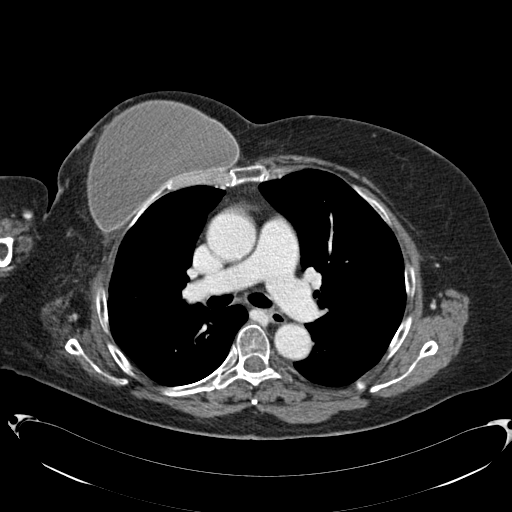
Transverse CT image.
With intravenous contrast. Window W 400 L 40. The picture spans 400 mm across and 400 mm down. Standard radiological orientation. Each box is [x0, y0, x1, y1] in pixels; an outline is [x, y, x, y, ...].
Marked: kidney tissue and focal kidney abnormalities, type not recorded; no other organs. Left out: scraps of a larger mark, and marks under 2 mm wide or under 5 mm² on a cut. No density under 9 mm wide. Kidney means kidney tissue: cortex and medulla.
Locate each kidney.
No kidney is on this slice, which lies about 16 cm above the level of the kidneys.
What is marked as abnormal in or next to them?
None.